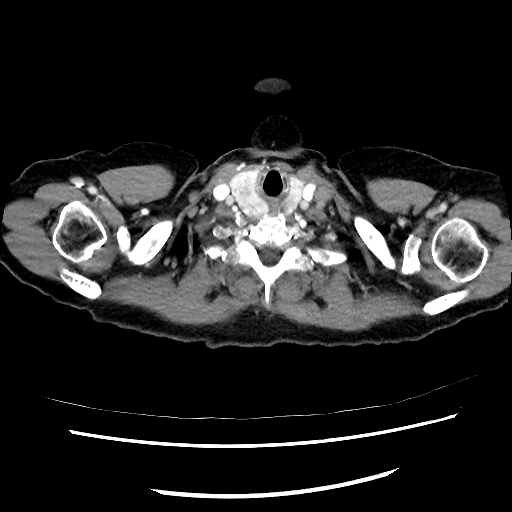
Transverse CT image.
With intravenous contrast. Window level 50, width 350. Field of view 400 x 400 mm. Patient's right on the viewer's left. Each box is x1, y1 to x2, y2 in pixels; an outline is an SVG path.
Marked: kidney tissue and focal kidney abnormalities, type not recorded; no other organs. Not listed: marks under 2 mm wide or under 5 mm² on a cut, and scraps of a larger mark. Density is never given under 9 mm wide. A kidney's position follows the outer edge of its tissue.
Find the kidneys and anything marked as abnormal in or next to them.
This slice is roughly 25 cm above the level of the kidneys and shows no kidney.